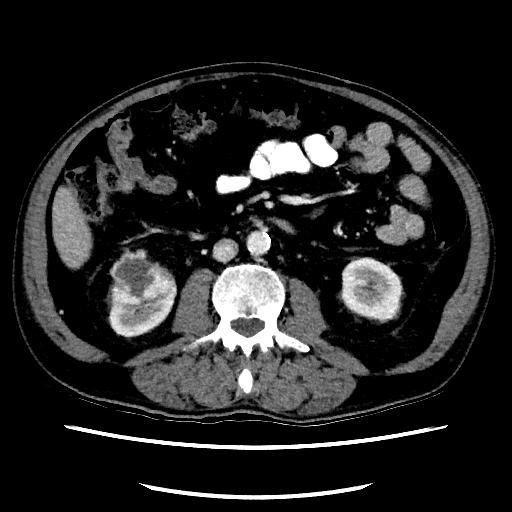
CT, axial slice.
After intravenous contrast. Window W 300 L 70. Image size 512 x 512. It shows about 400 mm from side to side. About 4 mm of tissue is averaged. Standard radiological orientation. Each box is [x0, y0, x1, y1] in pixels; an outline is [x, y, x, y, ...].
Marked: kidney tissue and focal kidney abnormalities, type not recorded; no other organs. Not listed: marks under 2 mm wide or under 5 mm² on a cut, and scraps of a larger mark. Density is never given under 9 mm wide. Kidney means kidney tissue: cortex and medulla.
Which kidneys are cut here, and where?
Right kidney tissue: in two parts, outline [151, 263, 155, 263, 163, 267, 174, 279, 176, 284, 176, 295, 171, 310, 161, 323, 143, 334, 133, 337, 126, 337, 118, 334, 110, 324, 109, 285, 110, 287, 110, 288, 112, 286, 112, 288, 116, 278, 128, 287, 128, 291, 132, 295, 136, 297, 141, 296, 143, 291, 152, 284, 154, 281, 149, 271] and outline [138, 251, 144, 251, 143, 252, 145, 254, 143, 254, 146, 255, 145, 258, 142, 259, 140, 258, 134, 258, 132, 259, 131, 258, 127, 258, 117, 268, 116, 275, 113, 276, 112, 268, 122, 258, 121, 256, 123, 256, 125, 254, 124, 253, 137, 253], at the level of its lower pole. Left kidney [338, 255, 404, 323], cut through its lower pole.
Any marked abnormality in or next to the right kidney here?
Yes. Abnormality of the right kidney, anterior part, 32 x 28 mm, at [115, 257, 155, 298]; attenuation near 30 HU, lower than the kidney tissue beside it (about 125 HU).
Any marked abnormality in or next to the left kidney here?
No. The left kidney shows no marked abnormality here.